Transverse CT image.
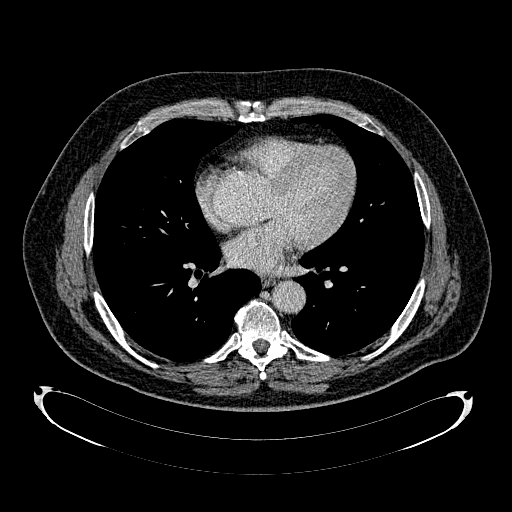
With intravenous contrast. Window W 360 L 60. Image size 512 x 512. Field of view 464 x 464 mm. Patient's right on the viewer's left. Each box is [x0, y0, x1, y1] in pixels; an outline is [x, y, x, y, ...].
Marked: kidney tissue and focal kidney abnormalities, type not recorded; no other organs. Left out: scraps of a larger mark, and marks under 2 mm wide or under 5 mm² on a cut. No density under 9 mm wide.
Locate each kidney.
The slice lies above the level of the kidneys, by about 12 cm; no kidney tissue is cut.
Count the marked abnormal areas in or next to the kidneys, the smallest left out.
None.